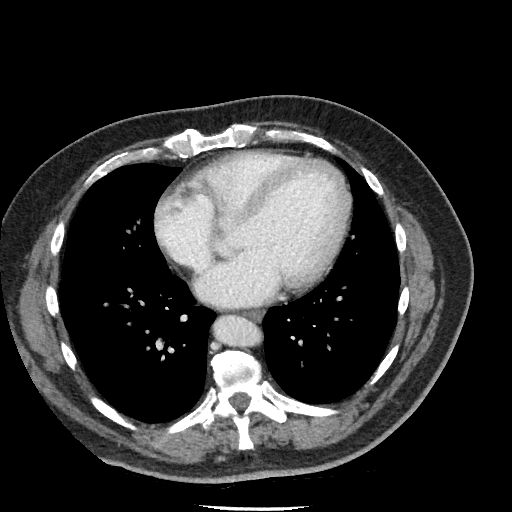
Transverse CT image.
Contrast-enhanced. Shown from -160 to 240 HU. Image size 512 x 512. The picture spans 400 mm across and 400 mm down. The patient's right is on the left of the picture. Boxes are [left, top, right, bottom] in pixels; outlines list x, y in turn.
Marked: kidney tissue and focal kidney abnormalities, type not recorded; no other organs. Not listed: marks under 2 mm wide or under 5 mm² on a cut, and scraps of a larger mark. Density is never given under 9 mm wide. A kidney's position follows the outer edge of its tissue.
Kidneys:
The slice lies above the level of the kidney, by roughly 7 cm; no kidney tissue is cut.